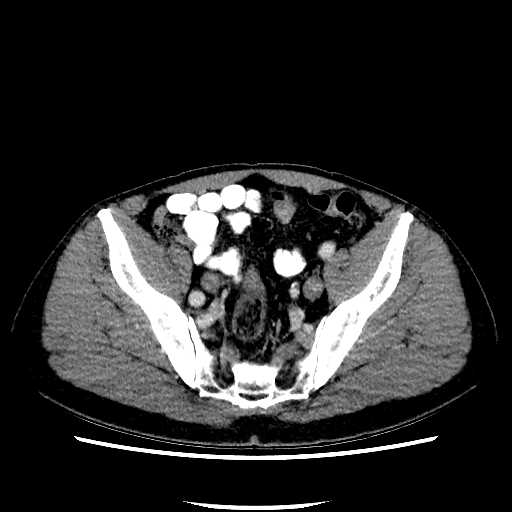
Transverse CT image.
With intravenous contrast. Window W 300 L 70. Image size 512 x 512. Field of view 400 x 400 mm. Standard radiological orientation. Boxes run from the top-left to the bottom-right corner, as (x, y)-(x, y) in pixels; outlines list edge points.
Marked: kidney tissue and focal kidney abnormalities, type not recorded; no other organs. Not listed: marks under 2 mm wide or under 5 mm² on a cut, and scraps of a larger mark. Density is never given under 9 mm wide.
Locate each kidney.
No kidney is on this slice, which lies about 13 cm below the level of the kidneys.
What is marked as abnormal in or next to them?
None.